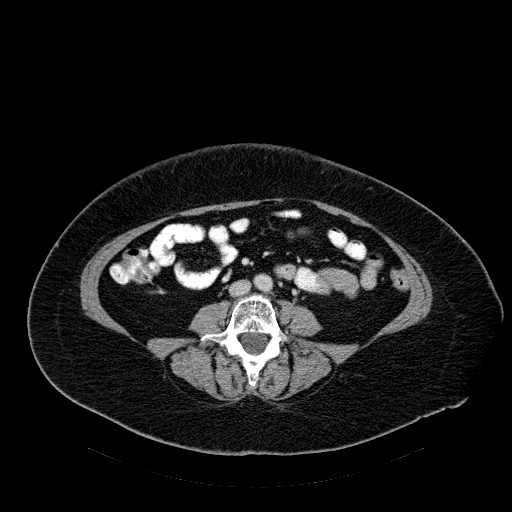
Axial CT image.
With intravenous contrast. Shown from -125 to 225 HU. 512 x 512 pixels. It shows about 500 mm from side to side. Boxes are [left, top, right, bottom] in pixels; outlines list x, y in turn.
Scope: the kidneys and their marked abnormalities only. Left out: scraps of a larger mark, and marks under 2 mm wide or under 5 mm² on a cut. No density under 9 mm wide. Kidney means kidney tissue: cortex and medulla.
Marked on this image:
The slice lies below the level of the kidneys, by about 3 cm; no kidney tissue is cut.